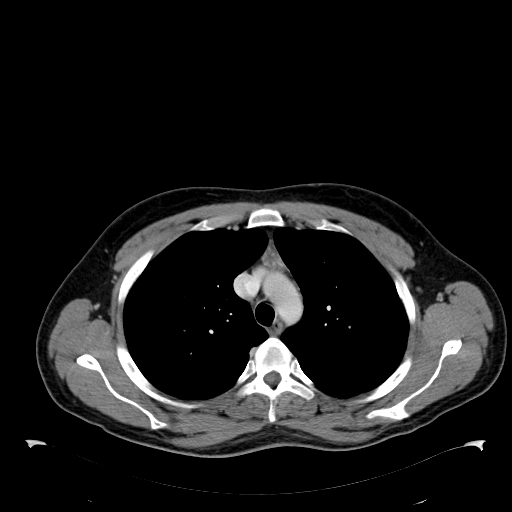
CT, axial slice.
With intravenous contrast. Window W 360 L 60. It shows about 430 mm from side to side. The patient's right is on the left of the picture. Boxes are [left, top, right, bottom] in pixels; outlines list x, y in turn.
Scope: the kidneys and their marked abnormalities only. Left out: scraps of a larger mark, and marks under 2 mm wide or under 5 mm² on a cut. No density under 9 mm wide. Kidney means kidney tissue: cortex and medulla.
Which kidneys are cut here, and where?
No kidney is on this slice, which lies about 21 cm above the level of the kidneys.
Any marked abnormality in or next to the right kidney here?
No.
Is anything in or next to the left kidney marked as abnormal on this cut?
No.